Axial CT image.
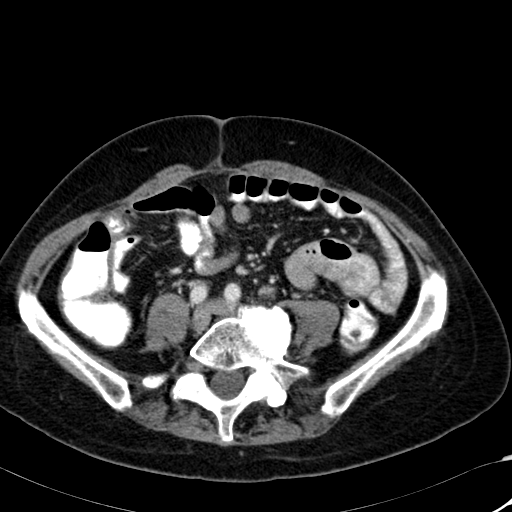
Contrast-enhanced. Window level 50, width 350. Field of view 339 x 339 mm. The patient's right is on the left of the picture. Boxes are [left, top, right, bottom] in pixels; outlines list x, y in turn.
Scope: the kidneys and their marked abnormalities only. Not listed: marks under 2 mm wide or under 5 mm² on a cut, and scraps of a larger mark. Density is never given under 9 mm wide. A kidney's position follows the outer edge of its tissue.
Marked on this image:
This slice is about 4 cm below the level of the kidney and shows no kidney.